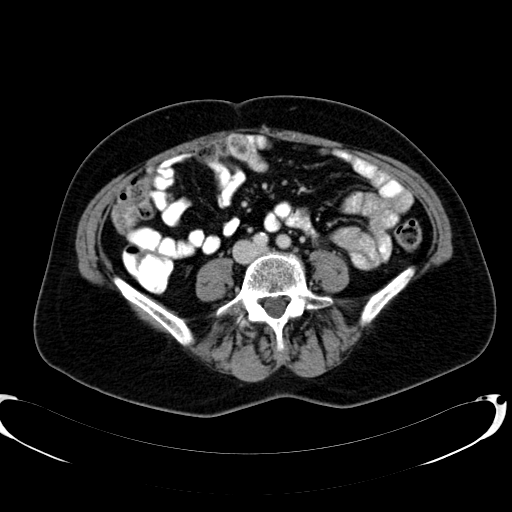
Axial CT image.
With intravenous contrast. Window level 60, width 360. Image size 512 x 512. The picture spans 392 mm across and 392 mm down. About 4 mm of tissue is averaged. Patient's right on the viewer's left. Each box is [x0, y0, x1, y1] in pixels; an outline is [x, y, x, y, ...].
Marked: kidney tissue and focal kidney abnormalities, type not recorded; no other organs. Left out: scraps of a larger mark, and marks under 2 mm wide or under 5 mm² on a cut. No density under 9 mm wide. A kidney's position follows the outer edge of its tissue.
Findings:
This slice is less than 3 cm below the level of the kidneys and shows no kidney.